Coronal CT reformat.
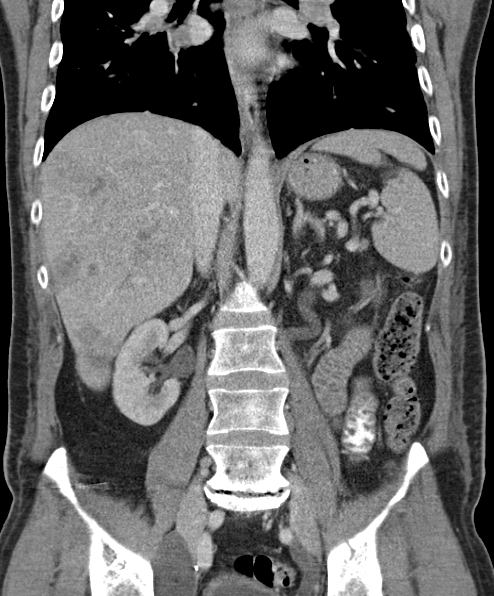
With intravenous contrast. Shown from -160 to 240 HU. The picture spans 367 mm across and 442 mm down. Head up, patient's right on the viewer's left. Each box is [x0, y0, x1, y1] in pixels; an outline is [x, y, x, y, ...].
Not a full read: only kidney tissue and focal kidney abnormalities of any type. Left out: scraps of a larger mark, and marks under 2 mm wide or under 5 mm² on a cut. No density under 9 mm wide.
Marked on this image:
Right kidney [112, 317, 182, 428]. No left kidney on this image.
The right kidney shows no marked abnormality here.